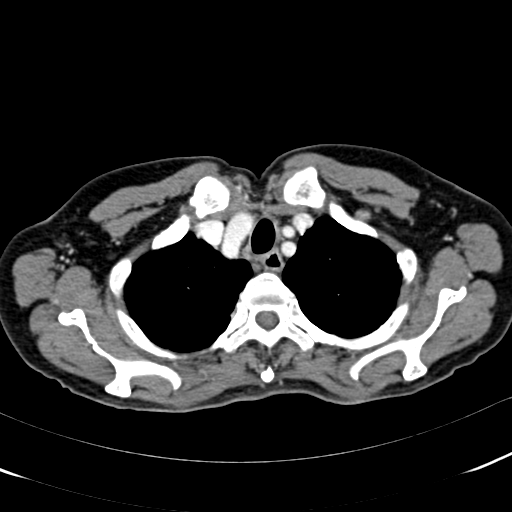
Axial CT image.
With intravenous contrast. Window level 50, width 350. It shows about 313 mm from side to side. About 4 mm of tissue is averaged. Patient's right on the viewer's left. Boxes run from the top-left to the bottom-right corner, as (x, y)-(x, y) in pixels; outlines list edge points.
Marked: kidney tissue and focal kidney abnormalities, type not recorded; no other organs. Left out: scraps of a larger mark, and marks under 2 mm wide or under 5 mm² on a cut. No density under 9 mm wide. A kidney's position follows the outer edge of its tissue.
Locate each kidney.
This slice is roughly 20 cm above the level of the kidneys and shows no kidney.
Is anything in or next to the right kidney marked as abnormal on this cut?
No.
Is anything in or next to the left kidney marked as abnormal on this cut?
No.